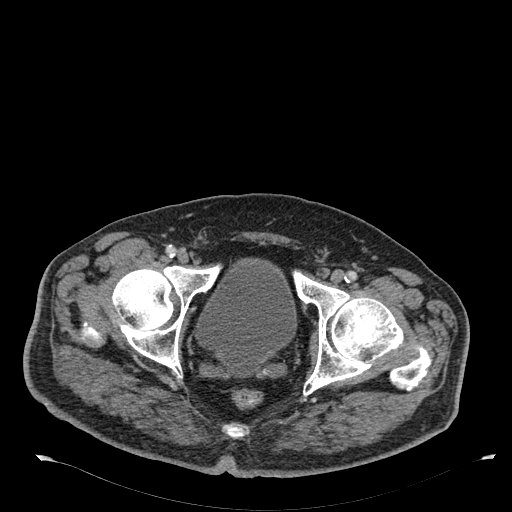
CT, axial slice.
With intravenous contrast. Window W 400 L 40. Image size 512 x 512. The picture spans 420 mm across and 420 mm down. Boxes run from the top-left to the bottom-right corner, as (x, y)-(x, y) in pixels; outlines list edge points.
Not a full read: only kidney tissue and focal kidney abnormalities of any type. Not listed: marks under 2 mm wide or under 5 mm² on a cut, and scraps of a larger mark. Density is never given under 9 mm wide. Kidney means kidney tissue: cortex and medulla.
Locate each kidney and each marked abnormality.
The slice lies below the level of the kidneys, by about 19 cm; no kidney tissue is cut.